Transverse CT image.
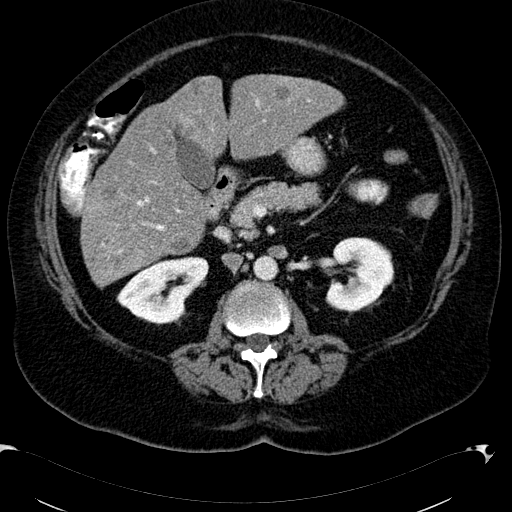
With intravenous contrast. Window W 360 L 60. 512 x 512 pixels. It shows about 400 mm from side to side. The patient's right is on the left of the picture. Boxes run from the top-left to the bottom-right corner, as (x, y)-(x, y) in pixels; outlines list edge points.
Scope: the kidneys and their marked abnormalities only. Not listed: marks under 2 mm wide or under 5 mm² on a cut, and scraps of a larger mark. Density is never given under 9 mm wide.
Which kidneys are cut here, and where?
Right kidney (115, 255)-(210, 326). Left kidney (324, 236)-(396, 313), cut through its middle third.
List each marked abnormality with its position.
No focal abnormality is marked in either kidney on this image.